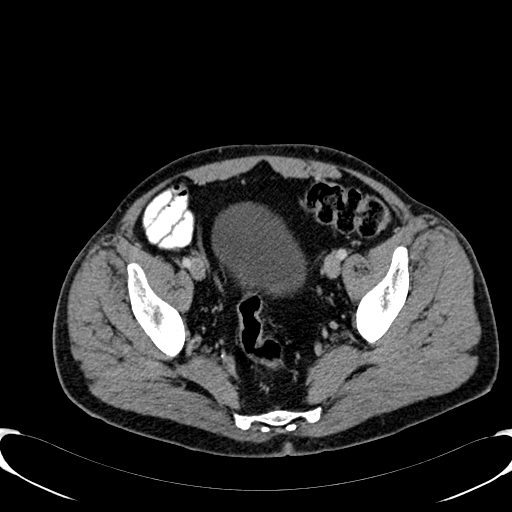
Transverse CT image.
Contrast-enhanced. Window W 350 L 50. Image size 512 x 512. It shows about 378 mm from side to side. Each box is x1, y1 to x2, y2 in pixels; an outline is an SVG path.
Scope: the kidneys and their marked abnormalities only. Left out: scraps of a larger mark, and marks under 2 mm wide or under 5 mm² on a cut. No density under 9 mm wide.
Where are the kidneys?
The slice lies below the level of the kidney, by about 10 cm; no kidney tissue is cut.
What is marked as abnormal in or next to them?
None.